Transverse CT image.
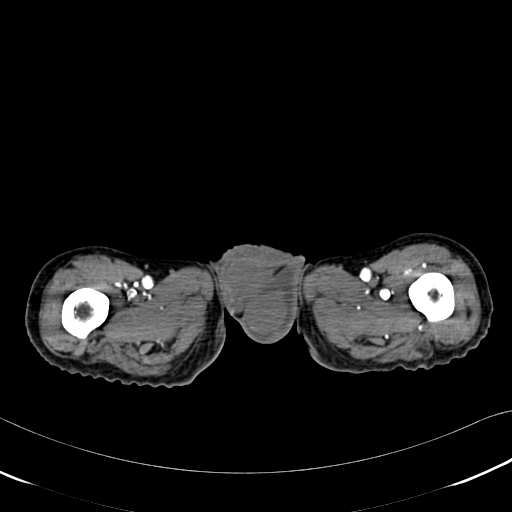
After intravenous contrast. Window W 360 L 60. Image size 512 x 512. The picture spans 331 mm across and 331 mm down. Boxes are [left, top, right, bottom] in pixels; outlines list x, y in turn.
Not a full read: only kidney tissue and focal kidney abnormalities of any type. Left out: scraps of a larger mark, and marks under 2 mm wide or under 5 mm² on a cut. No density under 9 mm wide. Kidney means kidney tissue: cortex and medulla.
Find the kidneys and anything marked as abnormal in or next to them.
The slice lies below the level of the kidneys, by about 28 cm; no kidney tissue is cut.